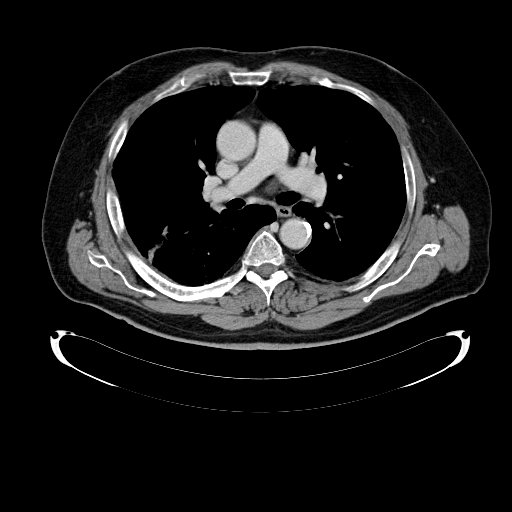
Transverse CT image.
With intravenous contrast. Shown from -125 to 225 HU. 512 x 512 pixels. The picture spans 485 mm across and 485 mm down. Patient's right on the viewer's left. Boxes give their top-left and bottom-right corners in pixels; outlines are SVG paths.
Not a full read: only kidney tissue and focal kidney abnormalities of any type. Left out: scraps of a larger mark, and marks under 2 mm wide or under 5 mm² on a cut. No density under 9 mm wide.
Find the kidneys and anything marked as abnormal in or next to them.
The slice lies above the level of the kidneys, by roughly 15 cm; no kidney tissue is cut.